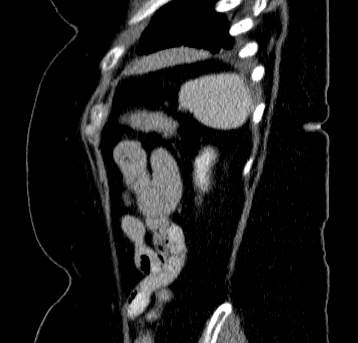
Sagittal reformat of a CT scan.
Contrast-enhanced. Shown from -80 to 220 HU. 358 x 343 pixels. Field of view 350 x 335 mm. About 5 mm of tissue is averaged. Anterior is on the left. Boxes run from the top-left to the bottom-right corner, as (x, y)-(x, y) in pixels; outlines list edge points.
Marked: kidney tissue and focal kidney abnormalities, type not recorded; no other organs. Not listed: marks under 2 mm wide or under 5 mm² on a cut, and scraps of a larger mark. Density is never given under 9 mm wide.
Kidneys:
Left kidney tissue: outline (205, 149) (214, 150) (216, 157) (214, 161) (214, 165) (210, 168) (210, 176) (209, 177) (210, 184) (207, 187) (207, 189) (199, 189) (194, 182) (194, 165) (197, 160) (197, 157) (201, 151) (203, 151).
No focal abnormality is marked in the left kidney on this image.